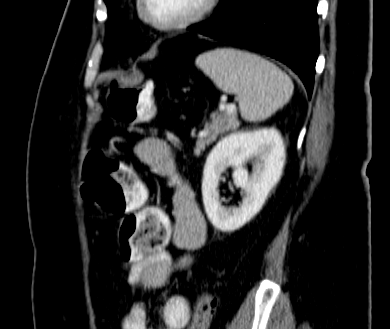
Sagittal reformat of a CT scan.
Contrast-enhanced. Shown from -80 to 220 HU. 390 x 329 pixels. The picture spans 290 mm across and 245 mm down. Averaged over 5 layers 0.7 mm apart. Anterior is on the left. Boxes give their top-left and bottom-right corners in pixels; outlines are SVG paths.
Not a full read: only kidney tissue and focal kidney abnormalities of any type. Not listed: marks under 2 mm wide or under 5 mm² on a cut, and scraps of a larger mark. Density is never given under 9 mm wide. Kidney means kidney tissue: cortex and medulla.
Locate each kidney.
The left renal parenchyma is at x1=200 y1=126 x2=288 y2=235.
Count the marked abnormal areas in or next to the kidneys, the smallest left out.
None to list on this cut.